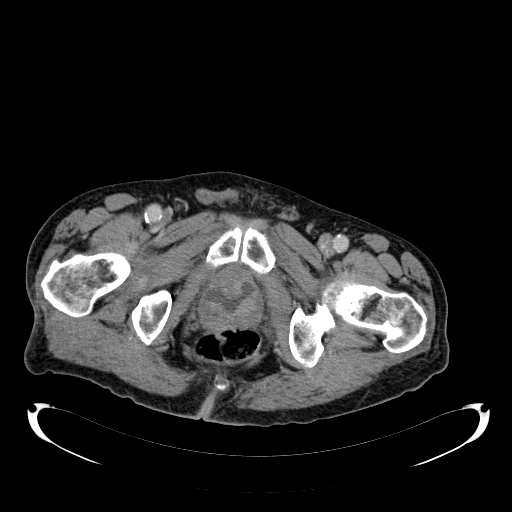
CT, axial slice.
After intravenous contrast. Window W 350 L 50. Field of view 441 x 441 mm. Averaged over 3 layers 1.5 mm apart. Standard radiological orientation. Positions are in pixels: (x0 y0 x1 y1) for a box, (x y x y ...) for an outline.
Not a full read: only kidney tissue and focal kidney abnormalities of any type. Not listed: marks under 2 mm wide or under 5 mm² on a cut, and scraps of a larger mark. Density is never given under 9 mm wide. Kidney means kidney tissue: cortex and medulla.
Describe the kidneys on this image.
The slice lies below the level of the kidneys, by about 16 cm; no kidney tissue is cut.